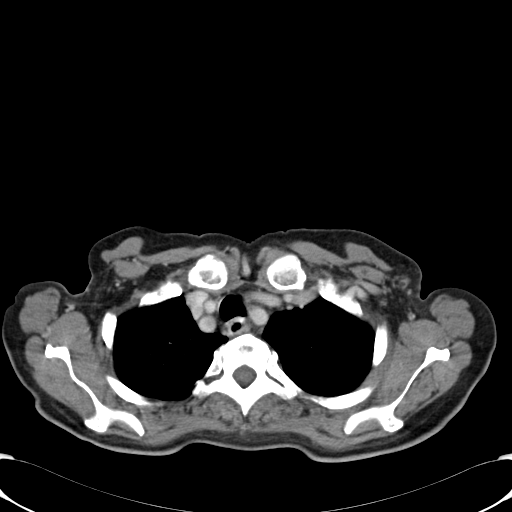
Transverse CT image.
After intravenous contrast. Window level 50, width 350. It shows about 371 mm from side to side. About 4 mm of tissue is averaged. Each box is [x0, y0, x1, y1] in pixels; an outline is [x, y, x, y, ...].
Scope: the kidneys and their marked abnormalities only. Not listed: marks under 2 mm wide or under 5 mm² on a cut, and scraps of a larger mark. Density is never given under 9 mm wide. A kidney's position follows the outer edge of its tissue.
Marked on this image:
This slice is roughly 26 cm above the level of the kidneys and shows no kidney.